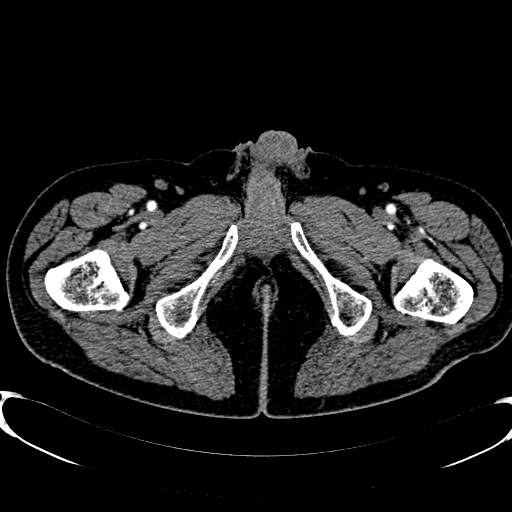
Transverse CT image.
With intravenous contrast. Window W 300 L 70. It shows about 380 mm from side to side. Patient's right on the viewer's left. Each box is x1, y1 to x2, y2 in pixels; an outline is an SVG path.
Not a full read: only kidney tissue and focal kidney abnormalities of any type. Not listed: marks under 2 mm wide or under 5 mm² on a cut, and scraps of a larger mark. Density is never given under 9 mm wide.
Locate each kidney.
The slice lies below the level of the kidneys, by roughly 25 cm; no kidney tissue is cut.
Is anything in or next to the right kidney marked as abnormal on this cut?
No.
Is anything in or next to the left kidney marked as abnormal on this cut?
No.